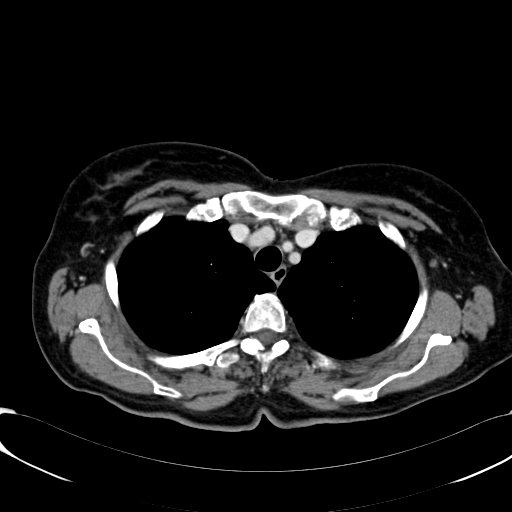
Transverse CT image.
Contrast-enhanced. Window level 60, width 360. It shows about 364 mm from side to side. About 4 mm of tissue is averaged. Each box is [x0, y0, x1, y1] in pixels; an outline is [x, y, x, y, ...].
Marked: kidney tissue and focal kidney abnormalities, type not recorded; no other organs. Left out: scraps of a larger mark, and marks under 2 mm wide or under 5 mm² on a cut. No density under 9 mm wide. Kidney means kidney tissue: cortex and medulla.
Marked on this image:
No kidney is on this slice, which lies roughly 24 cm above the level of the kidneys.